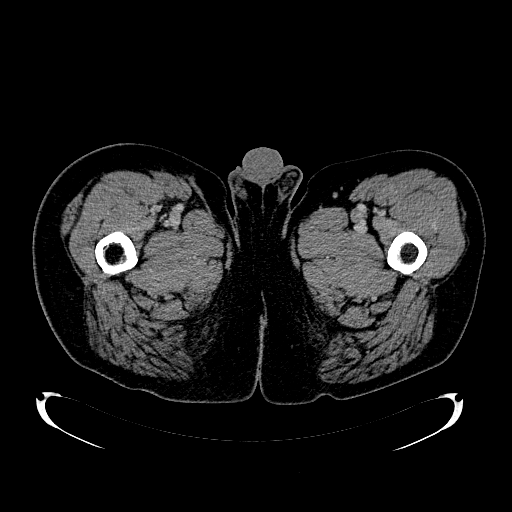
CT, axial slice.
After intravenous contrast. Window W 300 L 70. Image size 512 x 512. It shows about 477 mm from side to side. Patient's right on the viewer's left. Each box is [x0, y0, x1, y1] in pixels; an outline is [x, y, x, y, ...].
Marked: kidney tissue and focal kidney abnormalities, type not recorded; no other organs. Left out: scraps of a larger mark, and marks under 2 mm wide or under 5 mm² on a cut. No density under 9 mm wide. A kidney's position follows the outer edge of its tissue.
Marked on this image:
The slice lies below the level of the kidneys, by roughly 29 cm; no kidney tissue is cut.